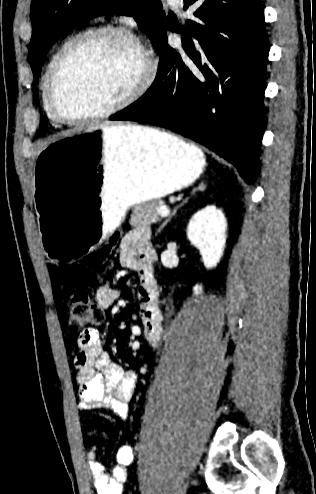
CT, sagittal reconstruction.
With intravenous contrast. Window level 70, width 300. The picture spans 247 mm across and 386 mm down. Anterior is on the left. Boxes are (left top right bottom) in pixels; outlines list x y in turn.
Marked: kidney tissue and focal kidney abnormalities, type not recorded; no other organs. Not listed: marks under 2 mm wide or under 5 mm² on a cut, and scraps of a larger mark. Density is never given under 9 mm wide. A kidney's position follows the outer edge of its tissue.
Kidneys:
Left kidney tissue: outline (208 206 215 207 218 211 220 211 227 222 223 235 223 239 225 244 221 248 221 261 220 264 215 264 213 268 204 267 202 255 199 253 199 250 188 240 187 233 188 222 202 208).
The left kidney shows no marked focal abnormality here.